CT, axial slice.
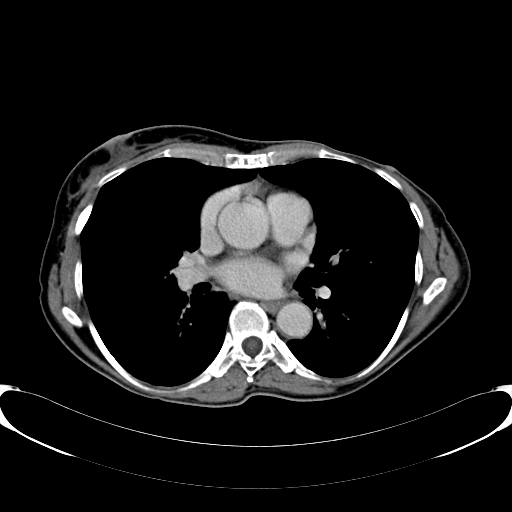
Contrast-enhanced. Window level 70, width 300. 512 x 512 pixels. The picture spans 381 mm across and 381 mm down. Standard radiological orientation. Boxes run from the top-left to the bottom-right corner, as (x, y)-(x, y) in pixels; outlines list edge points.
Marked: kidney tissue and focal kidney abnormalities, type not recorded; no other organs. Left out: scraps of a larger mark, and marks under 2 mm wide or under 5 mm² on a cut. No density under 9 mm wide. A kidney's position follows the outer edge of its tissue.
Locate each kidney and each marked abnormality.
This slice is roughly 12 cm above the level of the kidneys and shows no kidney.